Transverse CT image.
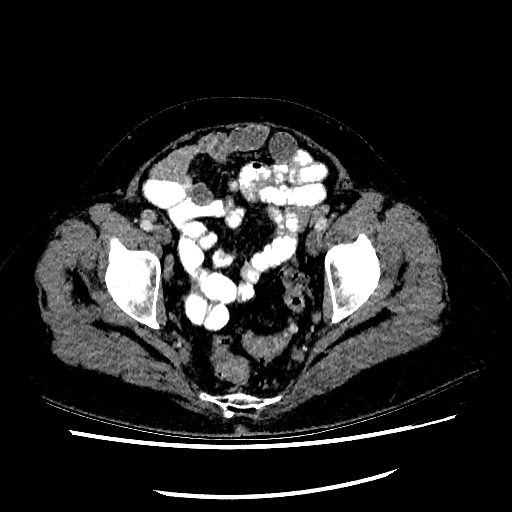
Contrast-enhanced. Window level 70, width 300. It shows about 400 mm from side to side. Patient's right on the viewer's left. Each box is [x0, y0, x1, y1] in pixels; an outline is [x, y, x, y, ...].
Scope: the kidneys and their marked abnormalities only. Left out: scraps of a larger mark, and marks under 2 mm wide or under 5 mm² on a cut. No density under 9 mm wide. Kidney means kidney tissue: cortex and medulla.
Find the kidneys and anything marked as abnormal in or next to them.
This slice is about 11 cm below the level of the kidneys and shows no kidney.